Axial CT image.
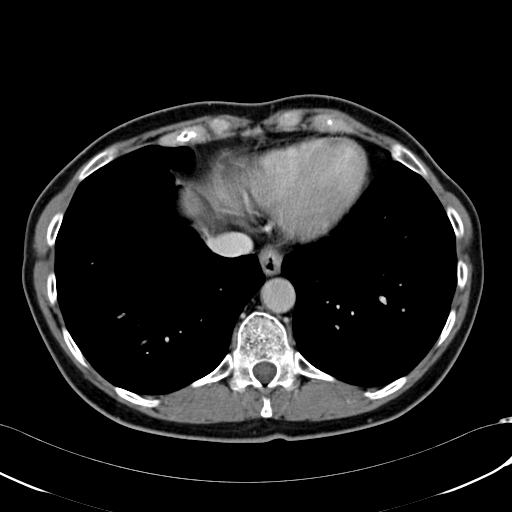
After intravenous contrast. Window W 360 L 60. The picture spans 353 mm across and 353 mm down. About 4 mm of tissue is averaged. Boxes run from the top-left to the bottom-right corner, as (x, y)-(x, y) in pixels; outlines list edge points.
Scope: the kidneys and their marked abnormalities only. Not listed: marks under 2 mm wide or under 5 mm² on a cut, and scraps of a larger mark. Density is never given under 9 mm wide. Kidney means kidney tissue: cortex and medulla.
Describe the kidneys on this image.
The slice lies above the level of the kidneys, by about 5 cm; no kidney tissue is cut.